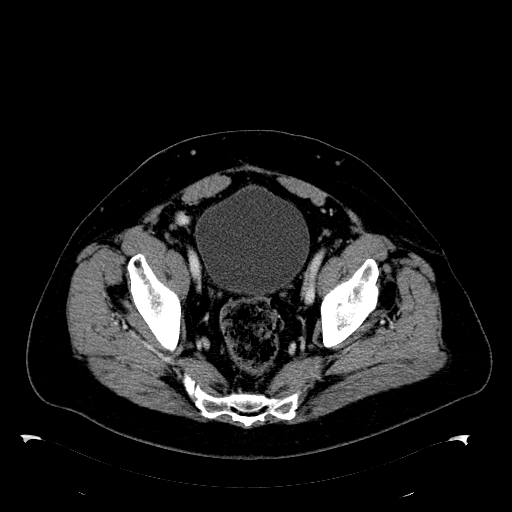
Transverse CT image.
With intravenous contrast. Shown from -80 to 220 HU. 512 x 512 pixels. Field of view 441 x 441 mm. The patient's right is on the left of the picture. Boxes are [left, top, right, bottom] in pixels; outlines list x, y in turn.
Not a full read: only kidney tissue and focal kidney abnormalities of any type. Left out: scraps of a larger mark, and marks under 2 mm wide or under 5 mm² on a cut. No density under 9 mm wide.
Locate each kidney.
This slice is about 14 cm below the level of the kidneys and shows no kidney.
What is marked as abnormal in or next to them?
None.